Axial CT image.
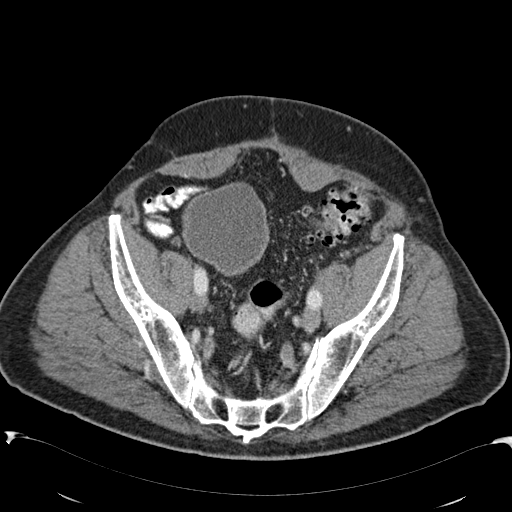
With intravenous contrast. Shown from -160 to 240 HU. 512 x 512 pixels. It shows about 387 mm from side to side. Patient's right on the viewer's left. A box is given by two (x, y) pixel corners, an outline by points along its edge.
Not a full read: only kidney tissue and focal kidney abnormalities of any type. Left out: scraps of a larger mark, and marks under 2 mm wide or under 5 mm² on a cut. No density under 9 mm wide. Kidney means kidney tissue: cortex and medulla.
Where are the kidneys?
No kidney is on this slice, which lies about 12 cm below the level of the kidneys.
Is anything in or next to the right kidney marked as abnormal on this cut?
No.
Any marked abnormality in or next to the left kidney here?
No.